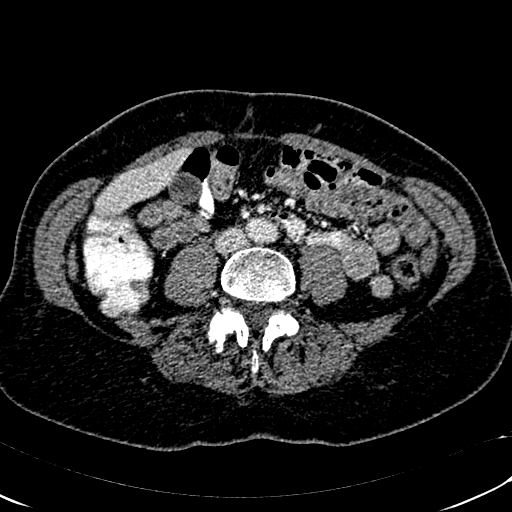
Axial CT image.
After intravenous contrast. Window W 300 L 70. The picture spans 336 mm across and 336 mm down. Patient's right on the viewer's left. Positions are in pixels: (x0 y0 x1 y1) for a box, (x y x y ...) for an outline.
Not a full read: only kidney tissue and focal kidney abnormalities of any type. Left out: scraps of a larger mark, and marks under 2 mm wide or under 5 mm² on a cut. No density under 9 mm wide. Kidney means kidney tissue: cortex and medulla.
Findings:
This slice is less than 3 cm below the level of the kidneys and shows no kidney.